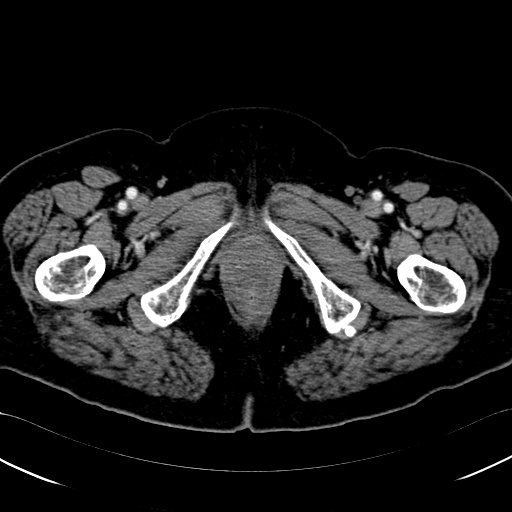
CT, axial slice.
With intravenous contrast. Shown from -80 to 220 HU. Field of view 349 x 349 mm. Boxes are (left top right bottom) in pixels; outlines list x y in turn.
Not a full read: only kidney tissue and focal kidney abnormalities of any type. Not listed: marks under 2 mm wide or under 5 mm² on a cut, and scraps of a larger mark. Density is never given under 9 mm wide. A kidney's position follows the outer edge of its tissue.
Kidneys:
No kidney is on this slice, which lies about 20 cm below the level of the kidneys.